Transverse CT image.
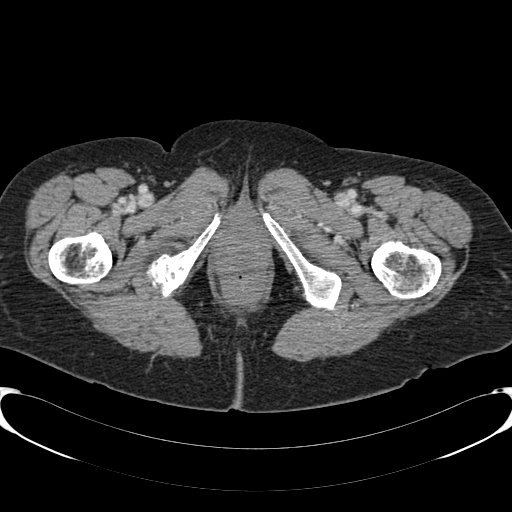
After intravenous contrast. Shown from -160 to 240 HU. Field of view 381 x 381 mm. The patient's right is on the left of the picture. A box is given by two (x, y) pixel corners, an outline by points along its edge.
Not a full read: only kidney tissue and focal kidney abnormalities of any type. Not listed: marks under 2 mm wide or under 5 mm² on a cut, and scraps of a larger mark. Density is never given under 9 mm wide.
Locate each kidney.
The slice lies below the level of the kidneys, by about 18 cm; no kidney tissue is cut.
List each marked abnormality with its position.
None.